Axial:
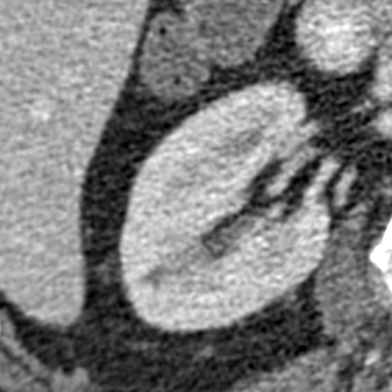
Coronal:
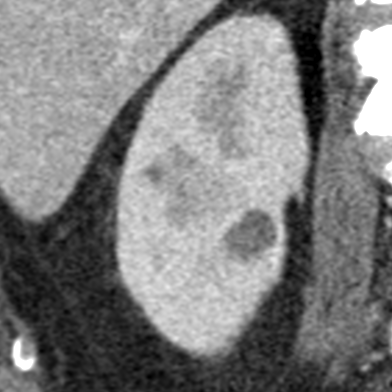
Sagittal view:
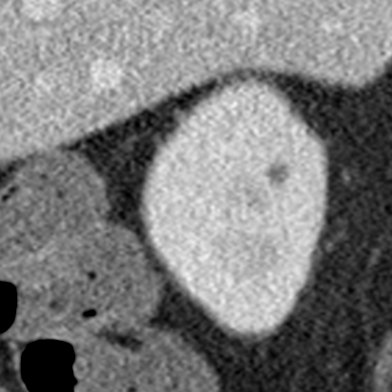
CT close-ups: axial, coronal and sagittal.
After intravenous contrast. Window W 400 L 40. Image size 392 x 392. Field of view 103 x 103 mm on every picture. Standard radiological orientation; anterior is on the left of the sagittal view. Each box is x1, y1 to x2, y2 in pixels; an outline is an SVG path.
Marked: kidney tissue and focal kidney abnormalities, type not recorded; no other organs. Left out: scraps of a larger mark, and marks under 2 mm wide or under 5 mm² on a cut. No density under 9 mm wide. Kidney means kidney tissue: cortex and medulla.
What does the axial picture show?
Right kidney tissue: outline M262 84H280L291 87L303 107V122L297 134L276 152L272 164L248 183L242 191L239 203L222 220H219L201 235L200 245L204 250L213 253L228 251L249 231L265 220L285 214L292 207L295 199L304 193L319 198L328 213V233L325 238L322 262L289 295L269 301L255 312L239 320L197 331H173L151 326L137 312L131 300V292L125 277V266L122 262L125 219L128 215V207L133 197L136 180L141 175L151 153L178 126L217 101Z, cut through its interpolar region.
The right kidney has a focal abnormality of 8 by 6 mm, posterolateral part, at x1=138 y1=263 x2=169 y2=289.
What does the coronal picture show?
Right kidney tissue: outline M255 15H267L274 19L286 36L295 64L300 111L308 131L306 155L310 164L304 179L295 188L282 213L280 228H275L271 216L267 212L248 209L226 234L225 240L228 247L246 261H252L272 248L275 245L277 229H282L286 244L279 273L271 288L247 315L228 347L213 355H201L164 336L121 278L116 248L120 188L126 168V156L140 118L147 103L172 68L193 44L214 26L232 18Z.
The right kidney has a focal abnormality of 6 by 5 mm, lateral part, at x1=140 y1=161 x2=165 y2=184. Focal abnormality of the right kidney, medial interpolar region, 14 by 13 mm, at x1=223 y1=206 x2=278 y2=264.
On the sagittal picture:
Right kidney tissue: outline M234 84H259L281 95L305 123L327 158L328 183L325 188L323 219L306 284L280 321L272 329L256 334L240 333L230 328L186 289L182 282L165 266L155 250L143 219L142 189L161 152L198 102L218 90Z.
The right kidney has a focal abnormality of 6 by 5 mm, posterior part, at x1=265 y1=161 x2=290 y2=185.
The focal abnormality at x1=138 y1=263 x2=169 y2=289 (axial), x1=140 y1=161 x2=165 y2=184 (coronal) and x1=265 y1=161 x2=290 y2=185 (sagittal) is one and the same: right kidney, posterolateral part, at the junction of the interpolar region and upper pole, transverse 7 mm, AP 6 mm, craniocaudal 5 mm.